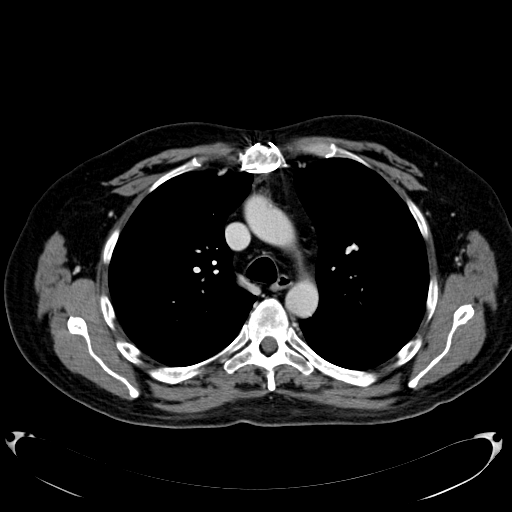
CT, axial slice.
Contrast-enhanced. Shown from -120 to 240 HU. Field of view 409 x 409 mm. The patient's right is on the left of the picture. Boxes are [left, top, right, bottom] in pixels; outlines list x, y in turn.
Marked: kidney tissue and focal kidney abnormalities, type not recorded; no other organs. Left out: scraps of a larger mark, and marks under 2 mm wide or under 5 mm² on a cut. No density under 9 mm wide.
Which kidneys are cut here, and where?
No kidney is on this slice, which lies about 16 cm above the level of the kidneys.
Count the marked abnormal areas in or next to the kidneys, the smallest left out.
None.